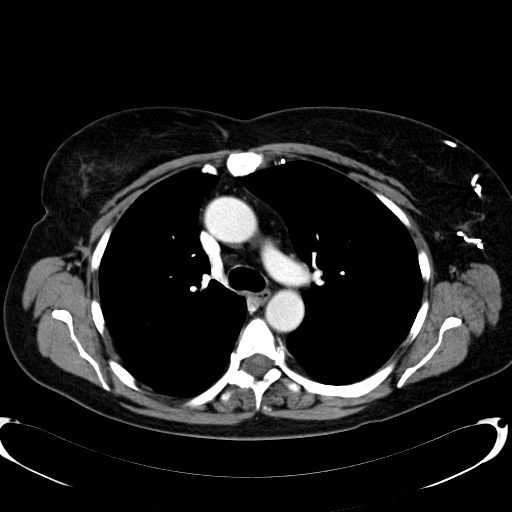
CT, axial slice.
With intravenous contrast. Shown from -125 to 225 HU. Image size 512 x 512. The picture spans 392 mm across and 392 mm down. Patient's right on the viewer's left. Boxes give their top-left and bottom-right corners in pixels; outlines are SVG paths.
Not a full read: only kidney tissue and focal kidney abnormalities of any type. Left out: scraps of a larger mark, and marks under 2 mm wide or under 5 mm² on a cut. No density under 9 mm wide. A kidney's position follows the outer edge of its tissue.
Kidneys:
This slice is about 20 cm above the level of the kidneys and shows no kidney.